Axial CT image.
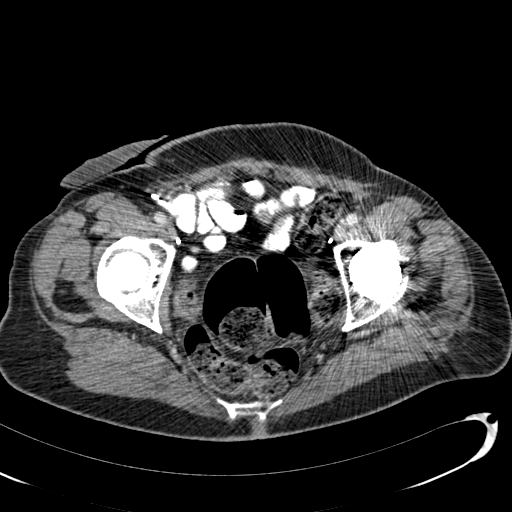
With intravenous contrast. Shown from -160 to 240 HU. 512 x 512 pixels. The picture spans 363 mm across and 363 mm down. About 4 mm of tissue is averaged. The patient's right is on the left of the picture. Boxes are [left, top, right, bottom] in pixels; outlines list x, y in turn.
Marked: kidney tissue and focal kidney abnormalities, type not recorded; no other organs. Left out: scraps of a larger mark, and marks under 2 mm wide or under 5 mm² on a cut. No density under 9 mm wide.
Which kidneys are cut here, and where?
The slice lies below the level of the kidneys, by about 12 cm; no kidney tissue is cut.
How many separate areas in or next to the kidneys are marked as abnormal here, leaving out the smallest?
None.